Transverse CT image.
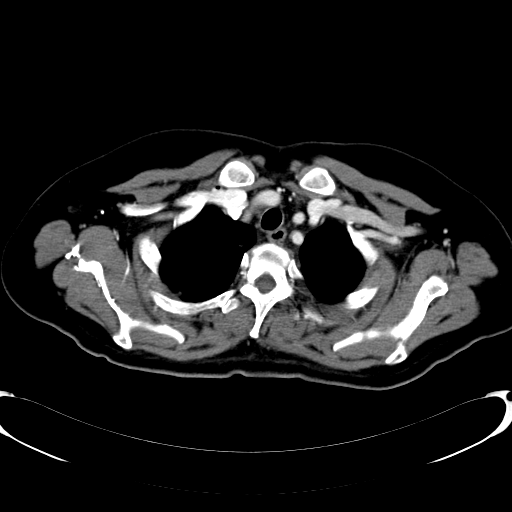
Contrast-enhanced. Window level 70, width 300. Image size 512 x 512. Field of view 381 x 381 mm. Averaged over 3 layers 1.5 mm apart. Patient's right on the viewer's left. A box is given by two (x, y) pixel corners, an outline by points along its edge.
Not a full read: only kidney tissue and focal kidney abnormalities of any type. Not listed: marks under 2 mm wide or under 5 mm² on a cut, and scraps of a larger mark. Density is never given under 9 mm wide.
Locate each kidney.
The slice lies above the level of the kidneys, by roughly 18 cm; no kidney tissue is cut.
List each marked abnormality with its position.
None.